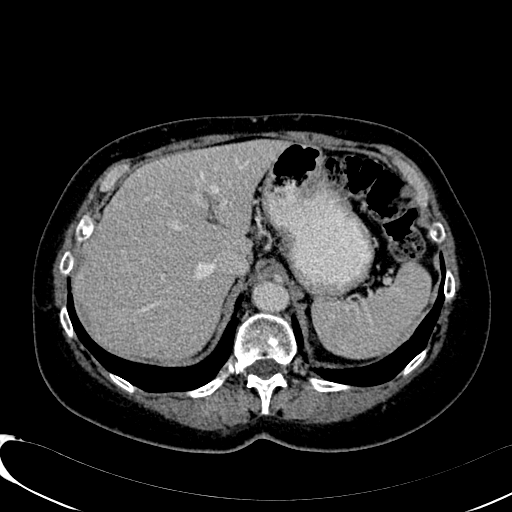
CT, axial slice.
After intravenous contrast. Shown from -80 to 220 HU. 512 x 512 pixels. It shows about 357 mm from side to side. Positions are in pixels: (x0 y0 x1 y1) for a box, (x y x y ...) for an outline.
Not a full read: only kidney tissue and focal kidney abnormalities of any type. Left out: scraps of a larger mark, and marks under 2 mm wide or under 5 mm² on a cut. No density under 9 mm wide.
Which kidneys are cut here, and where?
The slice lies above the level of the kidneys, by less than 3 cm; no kidney tissue is cut.
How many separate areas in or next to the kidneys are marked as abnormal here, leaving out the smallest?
None.